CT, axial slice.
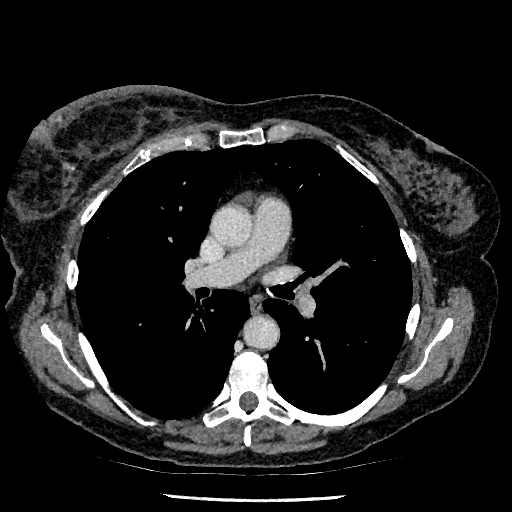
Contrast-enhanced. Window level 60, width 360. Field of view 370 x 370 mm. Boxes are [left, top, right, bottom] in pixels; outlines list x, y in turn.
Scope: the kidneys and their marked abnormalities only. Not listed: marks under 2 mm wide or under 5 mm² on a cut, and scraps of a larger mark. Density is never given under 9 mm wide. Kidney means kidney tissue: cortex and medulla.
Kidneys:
No kidney is on this slice, which lies roughly 15 cm above the level of the kidneys.